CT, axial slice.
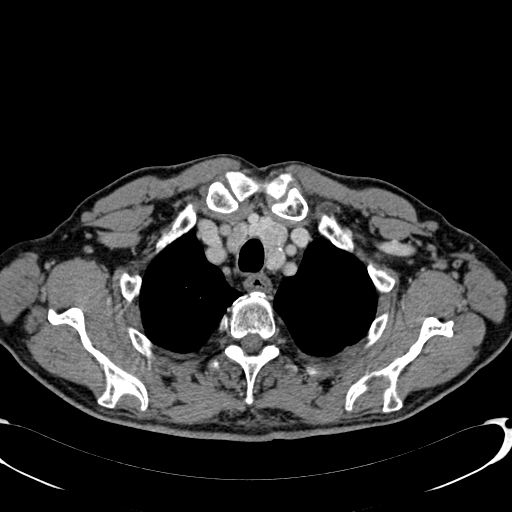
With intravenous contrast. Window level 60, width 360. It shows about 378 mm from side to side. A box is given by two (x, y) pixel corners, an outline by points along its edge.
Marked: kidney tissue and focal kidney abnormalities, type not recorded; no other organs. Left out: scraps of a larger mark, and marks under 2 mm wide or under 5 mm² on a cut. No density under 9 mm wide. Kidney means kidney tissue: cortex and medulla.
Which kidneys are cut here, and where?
No kidney is on this slice, which lies about 28 cm above the level of the kidneys.
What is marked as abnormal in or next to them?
None.